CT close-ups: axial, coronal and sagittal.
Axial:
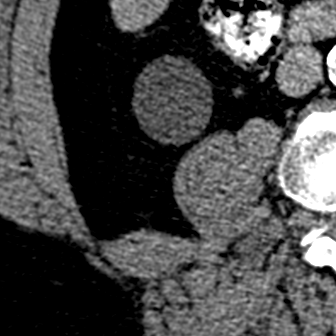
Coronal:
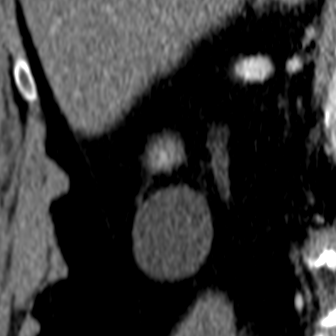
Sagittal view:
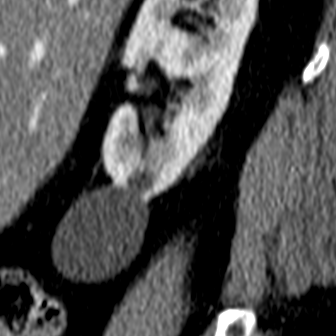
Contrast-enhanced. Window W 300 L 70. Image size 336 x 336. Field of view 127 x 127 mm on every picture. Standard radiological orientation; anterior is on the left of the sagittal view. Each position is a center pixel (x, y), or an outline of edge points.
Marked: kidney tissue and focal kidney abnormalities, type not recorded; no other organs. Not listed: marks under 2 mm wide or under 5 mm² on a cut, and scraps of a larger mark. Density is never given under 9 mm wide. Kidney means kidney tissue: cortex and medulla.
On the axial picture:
No right kidney tissue is outlined on this cut, only the focal lesion.
The right kidney has a focal lesion of 34 x 30 mm, outline (162, 56) (172, 56) (181, 58) (183, 60) (188, 60) (198, 70) (200, 70) (210, 85) (210, 96) (212, 98) (212, 104) (210, 106) (208, 123) (200, 135) (178, 145) (175, 143) (153, 140) (139, 128) (139, 124) (134, 116) (134, 87) (146, 65) (156, 58); mean about 15 HU, near water density.
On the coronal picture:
No right kidney tissue is outlined on this cut, only the focal lesion.
Focal lesion of the right kidney, 36 x 30 mm, outline (173, 186) (185, 186) (202, 197) (207, 205) (210, 216) (211, 242) (204, 262) (196, 271) (186, 278) (166, 281) (154, 278) (148, 272) (142, 270) (139, 266) (133, 250) (133, 243) (135, 241) (134, 228) (137, 222) (136, 214) (138, 208) (144, 206) (158, 192) (164, 191).
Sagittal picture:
Right kidney tissue: outline (147, 0) (183, 0) (178, 6) (171, 19) (174, 24) (181, 31) (194, 34) (204, 32) (210, 26) (211, 13) (209, 0) (258, 0) (257, 19) (247, 35) (247, 40) (240, 63) (234, 77) (230, 98) (217, 121) (215, 128) (205, 139) (195, 157) (174, 182) (149, 199) (144, 198) (144, 192) (150, 191) (153, 188) (154, 180) (158, 175) (158, 173) (150, 164) (140, 164) (127, 178) (125, 181) (125, 186) (118, 187) (107, 171) (104, 162) (104, 138) (110, 124) (114, 120) (118, 108) (127, 105) (134, 108) (138, 115) (137, 122) (139, 136) (142, 139) (158, 140) (163, 135) (165, 126) (172, 123) (178, 115) (184, 92) (190, 82) (186, 78) (166, 71) (159, 64) (149, 64) (145, 67) (137, 69) (130, 69) (126, 66) (124, 61) (126, 46) (135, 33) (137, 16) (partly outside the picture).
- Focal lesion of the right kidney, anterior lower pole, 54 x 30 mm, outline (141, 163) (151, 164) (159, 173) (154, 181) (153, 189) (144, 194) (143, 197) (148, 214) (143, 239) (135, 257) (117, 274) (105, 279) (102, 282) (73, 282) (70, 279) (65, 278) (60, 273) (60, 270) (54, 260) (53, 247) (56, 241) (58, 228) (69, 211) (82, 196) (89, 191) (95, 191) (104, 186) (122, 187) (125, 184) (124, 181) (128, 175) (137, 165).
The focal lesion at center (173, 100) (axial), center (172, 233) (coronal) and center (106, 222) (sagittal) is one and the same: right kidney, lower pole, transverse 29 mm, AP 40 mm, craniocaudal 45 mm.